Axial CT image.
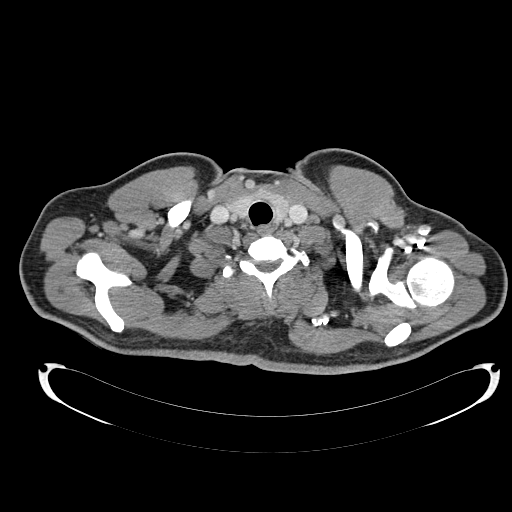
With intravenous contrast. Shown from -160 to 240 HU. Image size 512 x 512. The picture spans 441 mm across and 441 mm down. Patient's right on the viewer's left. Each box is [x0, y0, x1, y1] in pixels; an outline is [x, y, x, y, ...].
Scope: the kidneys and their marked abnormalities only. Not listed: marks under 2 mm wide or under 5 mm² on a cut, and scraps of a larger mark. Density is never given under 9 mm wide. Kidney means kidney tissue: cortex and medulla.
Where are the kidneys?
This slice is roughly 25 cm above the level of the kidneys and shows no kidney.
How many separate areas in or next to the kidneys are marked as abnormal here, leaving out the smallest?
None.